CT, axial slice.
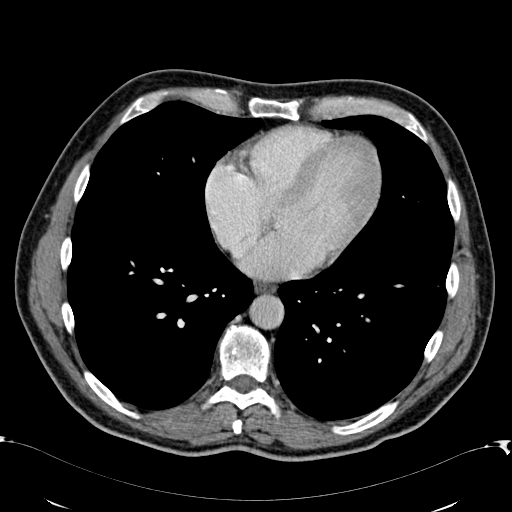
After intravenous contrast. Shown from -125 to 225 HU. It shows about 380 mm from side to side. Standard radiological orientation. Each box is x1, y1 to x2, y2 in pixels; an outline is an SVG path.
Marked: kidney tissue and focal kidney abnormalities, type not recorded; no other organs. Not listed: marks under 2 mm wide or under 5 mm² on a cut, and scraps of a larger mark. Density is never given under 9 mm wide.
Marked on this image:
The slice lies above the level of the kidneys, by roughly 7 cm; no kidney tissue is cut.